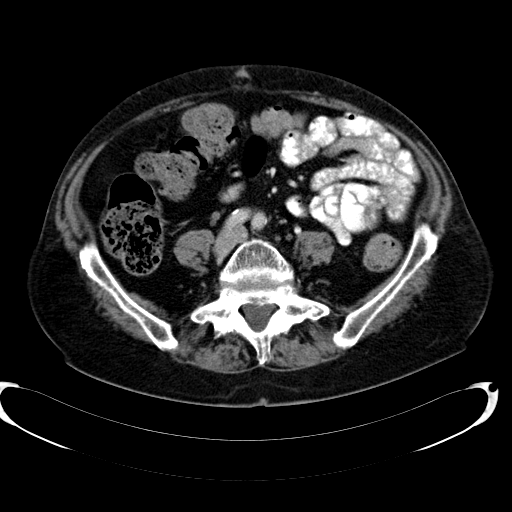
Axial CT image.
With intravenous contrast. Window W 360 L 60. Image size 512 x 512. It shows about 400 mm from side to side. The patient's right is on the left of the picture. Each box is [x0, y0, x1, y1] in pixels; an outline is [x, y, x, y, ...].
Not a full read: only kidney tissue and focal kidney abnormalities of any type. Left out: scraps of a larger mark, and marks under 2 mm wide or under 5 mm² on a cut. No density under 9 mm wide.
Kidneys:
The slice lies below the level of the kidneys, by less than 3 cm; no kidney tissue is cut.